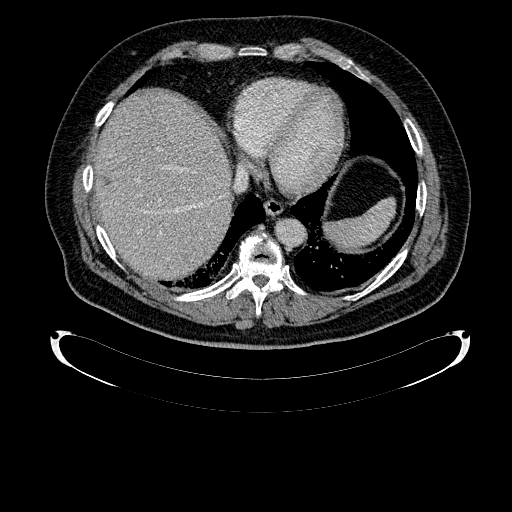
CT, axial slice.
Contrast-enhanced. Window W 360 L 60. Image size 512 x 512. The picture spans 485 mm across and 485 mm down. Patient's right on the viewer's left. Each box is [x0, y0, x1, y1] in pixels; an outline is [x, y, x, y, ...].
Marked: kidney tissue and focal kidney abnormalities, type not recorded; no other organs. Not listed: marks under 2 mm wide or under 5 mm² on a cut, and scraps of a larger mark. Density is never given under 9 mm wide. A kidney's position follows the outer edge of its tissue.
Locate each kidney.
This slice is roughly 7 cm above the level of the kidneys and shows no kidney.
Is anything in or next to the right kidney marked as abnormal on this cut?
No.
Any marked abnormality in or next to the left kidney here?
No.